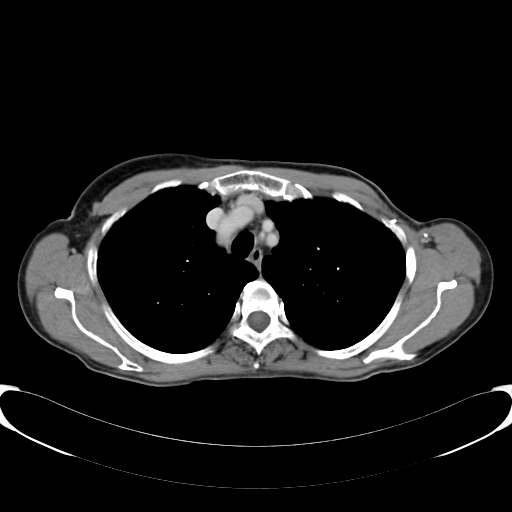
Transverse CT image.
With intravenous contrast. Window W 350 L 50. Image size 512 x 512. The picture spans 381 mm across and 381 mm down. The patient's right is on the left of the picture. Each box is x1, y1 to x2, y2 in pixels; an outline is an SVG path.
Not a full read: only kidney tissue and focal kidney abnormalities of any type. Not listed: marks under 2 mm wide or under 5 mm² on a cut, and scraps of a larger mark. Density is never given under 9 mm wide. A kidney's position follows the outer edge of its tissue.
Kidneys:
This slice is about 19 cm above the level of the kidneys and shows no kidney.